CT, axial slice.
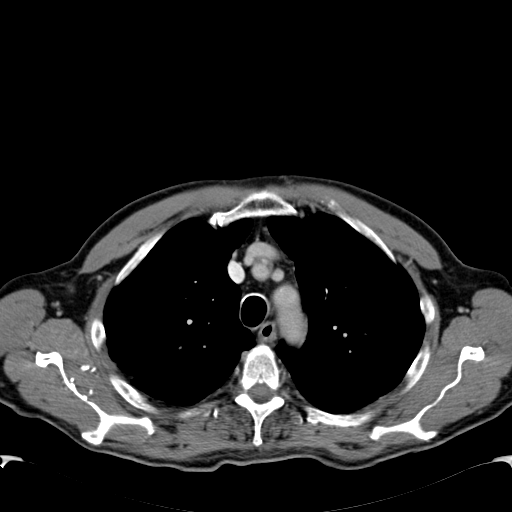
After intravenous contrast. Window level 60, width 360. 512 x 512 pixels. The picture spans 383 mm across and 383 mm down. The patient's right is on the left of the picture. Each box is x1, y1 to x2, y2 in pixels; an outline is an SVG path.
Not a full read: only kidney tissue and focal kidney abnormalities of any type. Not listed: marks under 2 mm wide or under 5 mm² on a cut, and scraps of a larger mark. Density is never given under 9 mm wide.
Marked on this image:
No kidney is on this slice, which lies roughly 20 cm above the level of the kidneys.